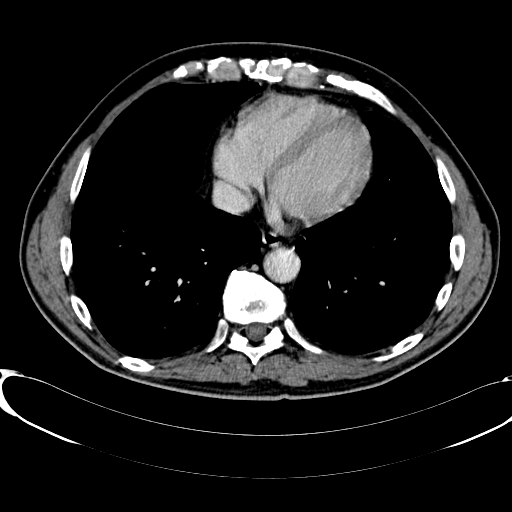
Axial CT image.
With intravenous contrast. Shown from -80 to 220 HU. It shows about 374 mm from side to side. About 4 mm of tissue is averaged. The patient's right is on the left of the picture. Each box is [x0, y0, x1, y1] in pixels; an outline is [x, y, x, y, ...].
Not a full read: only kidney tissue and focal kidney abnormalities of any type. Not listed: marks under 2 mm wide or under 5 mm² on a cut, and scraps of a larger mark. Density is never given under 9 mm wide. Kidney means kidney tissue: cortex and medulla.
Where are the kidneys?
This slice is roughly 7 cm above the level of the kidneys and shows no kidney.
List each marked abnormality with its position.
None.